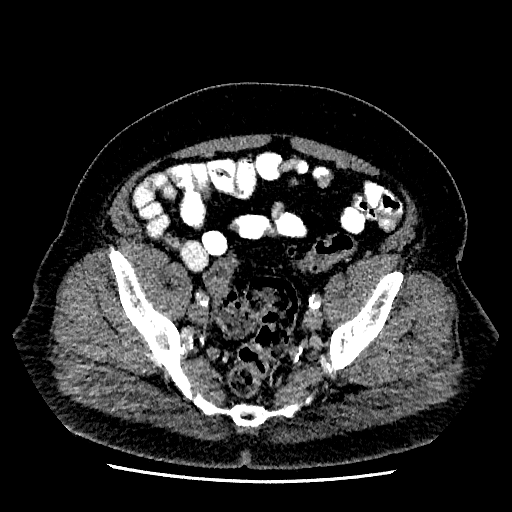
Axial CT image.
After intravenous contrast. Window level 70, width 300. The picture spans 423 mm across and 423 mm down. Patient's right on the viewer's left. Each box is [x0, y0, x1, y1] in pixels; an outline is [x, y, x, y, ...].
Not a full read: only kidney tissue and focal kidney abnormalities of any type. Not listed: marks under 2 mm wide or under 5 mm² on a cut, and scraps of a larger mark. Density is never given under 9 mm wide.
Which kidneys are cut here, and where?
No kidney is on this slice, which lies roughly 8 cm below the level of the kidneys.
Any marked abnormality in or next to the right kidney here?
No.
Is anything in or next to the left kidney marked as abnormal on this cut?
No.